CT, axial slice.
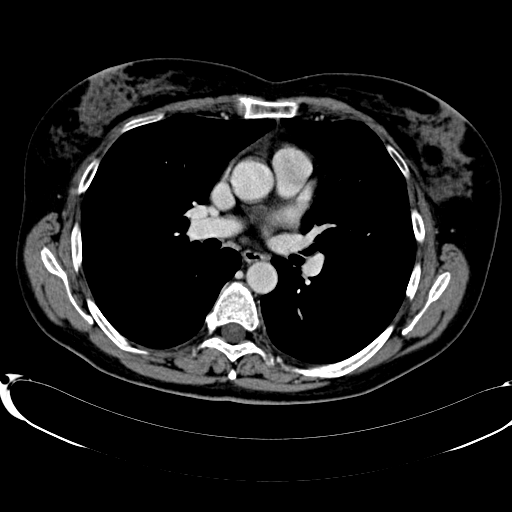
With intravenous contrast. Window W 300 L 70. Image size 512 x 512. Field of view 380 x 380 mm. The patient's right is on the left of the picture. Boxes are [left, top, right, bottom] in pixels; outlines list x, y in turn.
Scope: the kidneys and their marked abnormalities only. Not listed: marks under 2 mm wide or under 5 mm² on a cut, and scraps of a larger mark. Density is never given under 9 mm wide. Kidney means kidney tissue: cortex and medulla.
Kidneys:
This slice is about 16 cm above the level of the kidneys and shows no kidney.